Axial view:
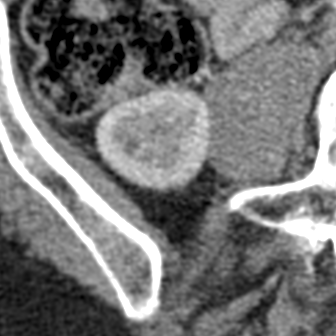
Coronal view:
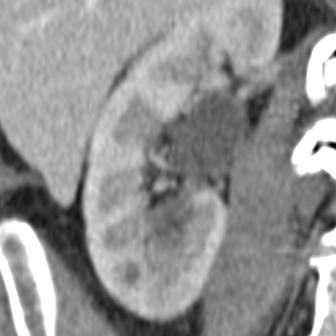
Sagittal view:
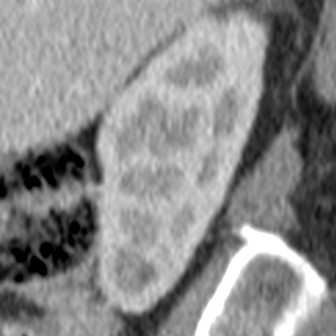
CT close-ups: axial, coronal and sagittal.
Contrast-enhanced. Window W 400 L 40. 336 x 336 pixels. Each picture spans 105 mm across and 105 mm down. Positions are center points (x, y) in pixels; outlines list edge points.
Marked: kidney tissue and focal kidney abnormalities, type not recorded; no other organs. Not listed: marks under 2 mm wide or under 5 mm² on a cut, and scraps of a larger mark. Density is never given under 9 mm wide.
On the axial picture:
Right kidney tissue: outline (167, 86) (180, 86) (190, 91) (196, 91) (205, 98) (205, 103) (208, 106) (208, 114) (213, 117) (213, 129) (208, 132) (208, 156) (205, 159) (205, 165) (195, 177) (190, 177) (185, 185) (179, 185) (176, 188) (165, 188) (163, 190) (143, 188) (137, 185) (134, 180) (128, 179) (106, 163) (97, 145) (97, 126) (100, 120) (109, 111) (117, 108) (124, 99) (138, 97) (152, 88) (165, 88), at the level of its lower pole.
6 by 5 mm focal abnormality of the right kidney, lateral part, at center (130, 146).
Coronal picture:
Right kidney tissue: outline (200, 0) (276, 0) (279, 9) (279, 42) (265, 65) (239, 65) (233, 59) (231, 53) (222, 53) (218, 63) (202, 78) (190, 102) (177, 116) (175, 121) (165, 128) (155, 145) (147, 164) (144, 183) (147, 192) (148, 210) (157, 221) (161, 231) (165, 234) (177, 233) (183, 227) (188, 216) (189, 202) (204, 191) (218, 192) (221, 197) (224, 208) (224, 231) (216, 261) (208, 275) (203, 293) (196, 304) (183, 315) (173, 319) (148, 319) (130, 311) (109, 291) (99, 277) (94, 261) (89, 256) (84, 202) (90, 143) (104, 105) (132, 67) (148, 49) (155, 46) (161, 40) (178, 19) (185, 15).
The right kidney has a focal abnormality of 6 by 5 mm, lower pole, at center (131, 276).
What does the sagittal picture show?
Right kidney tissue: outline (222, 21) (252, 22) (262, 28) (263, 47) (260, 63) (260, 93) (254, 113) (254, 125) (249, 135) (243, 157) (237, 164) (232, 175) (223, 207) (212, 222) (206, 239) (199, 245) (188, 266) (180, 274) (169, 293) (166, 296) (160, 297) (153, 306) (142, 314) (131, 315) (118, 307) (108, 304) (107, 298) (97, 280) (94, 247) (99, 227) (97, 220) (97, 199) (95, 195) (95, 187) (101, 175) (97, 158) (99, 125) (114, 96) (141, 72) (175, 37) (196, 22).
Right renal focal abnormality, at center (125, 180); only its edge is cut here. The right kidney has a focal abnormality of 7 by 4 mm, lower pole, at center (146, 277). Focal abnormality of the right kidney, at center (256, 16); seen only at its margin on this cut.
The focal abnormality at center (130, 146) (axial), center (131, 276) (coronal) and center (146, 277) (sagittal) is one and the same: right kidney, lateral lower pole, 5 mm wide, 6 mm deep and 6 mm tall on these cuts.